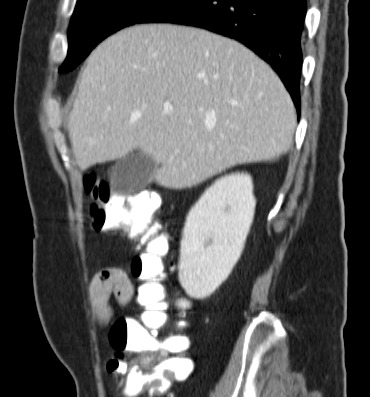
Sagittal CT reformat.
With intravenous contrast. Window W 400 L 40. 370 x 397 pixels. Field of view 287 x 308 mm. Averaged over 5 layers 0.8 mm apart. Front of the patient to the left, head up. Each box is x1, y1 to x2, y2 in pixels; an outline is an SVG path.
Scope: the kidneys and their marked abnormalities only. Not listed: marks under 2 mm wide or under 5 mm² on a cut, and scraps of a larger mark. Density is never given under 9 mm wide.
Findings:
The right renal parenchyma is at x1=177 y1=173 x2=257 y2=301.
No focal abnormality is marked in the right kidney on this image.